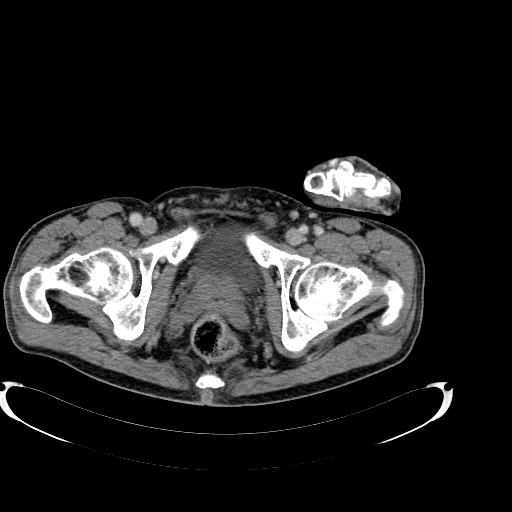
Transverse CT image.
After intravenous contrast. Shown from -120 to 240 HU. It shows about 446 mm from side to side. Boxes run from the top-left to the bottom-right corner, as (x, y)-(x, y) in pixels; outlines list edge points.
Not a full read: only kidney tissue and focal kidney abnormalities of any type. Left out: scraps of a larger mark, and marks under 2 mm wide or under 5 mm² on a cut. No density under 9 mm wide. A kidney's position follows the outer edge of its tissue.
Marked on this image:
The slice lies below the level of the kidneys, by about 17 cm; no kidney tissue is cut.